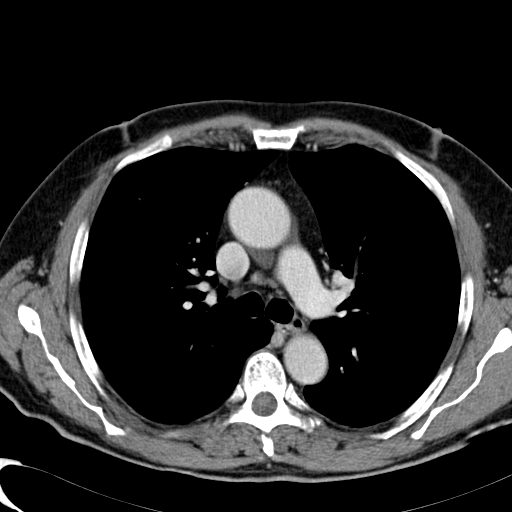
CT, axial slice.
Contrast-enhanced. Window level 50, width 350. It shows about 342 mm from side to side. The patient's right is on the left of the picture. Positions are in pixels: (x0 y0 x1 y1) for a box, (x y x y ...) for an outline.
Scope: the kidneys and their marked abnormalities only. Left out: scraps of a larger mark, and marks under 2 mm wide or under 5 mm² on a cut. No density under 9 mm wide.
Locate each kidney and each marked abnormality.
No kidney is on this slice, which lies about 17 cm above the level of the kidneys.